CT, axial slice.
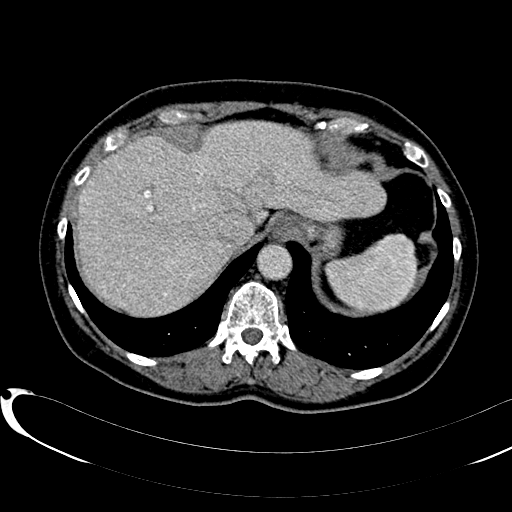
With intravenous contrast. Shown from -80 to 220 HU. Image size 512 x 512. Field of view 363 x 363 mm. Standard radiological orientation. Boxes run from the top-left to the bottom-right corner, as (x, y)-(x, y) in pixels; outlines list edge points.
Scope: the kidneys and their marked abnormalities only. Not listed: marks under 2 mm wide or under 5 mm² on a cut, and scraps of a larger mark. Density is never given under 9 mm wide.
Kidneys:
No kidney is on this slice, which lies roughly 3 cm above the level of the kidneys.